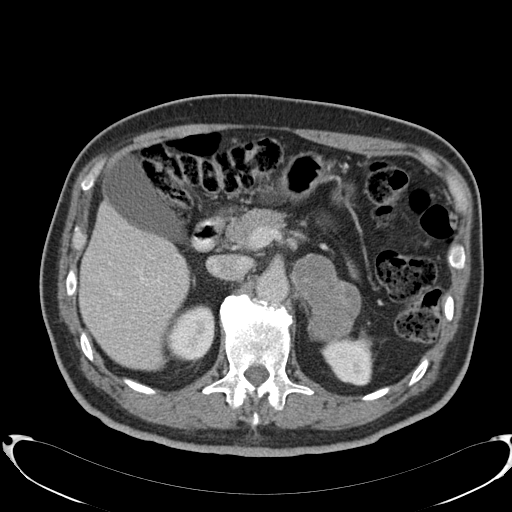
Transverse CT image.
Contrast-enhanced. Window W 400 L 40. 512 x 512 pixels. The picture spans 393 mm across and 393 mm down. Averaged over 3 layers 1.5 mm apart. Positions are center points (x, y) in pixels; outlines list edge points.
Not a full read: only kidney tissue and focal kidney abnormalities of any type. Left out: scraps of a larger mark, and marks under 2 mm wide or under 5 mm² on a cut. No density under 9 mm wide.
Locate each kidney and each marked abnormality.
Right kidney tissue: outline (195, 307) (207, 307) (211, 311) (213, 318) (214, 316) (214, 337) (210, 348) (202, 357) (198, 358) (197, 360) (186, 360) (185, 358) (175, 356) (172, 353) (171, 348) (169, 347) (169, 334) (171, 333) (173, 324) (175, 323) (176, 319) (185, 311) (194, 309); the slice crosses its upper pole. Left kidney tissue: outline (341, 340) (362, 341) (370, 349) (373, 366) (371, 367) (370, 382) (365, 386) (357, 386) (356, 384) (343, 382) (342, 380) (337, 378) (334, 371) (328, 365) (326, 359) (324, 358) (322, 352) (323, 348) (332, 341); the slice crosses its upper pole.
No focal abnormality is marked in either kidney on this image.